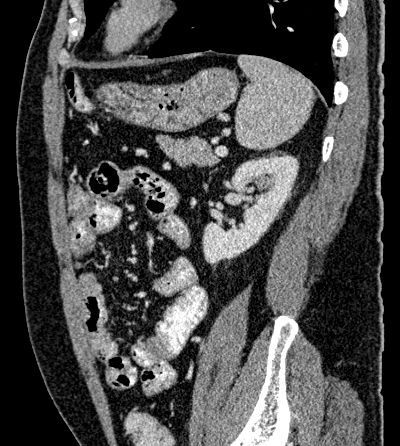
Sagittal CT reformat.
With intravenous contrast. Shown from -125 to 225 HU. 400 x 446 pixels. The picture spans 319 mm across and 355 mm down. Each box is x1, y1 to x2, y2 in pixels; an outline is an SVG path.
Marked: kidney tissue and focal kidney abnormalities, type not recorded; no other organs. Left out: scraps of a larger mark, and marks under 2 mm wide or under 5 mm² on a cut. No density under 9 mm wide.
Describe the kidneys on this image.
Left kidney tissue: outline M279 155H292L298 162V170L294 183L282 206L278 210L271 225L258 241L234 258H225L214 263L206 260L204 254L205 229L211 223L219 225L227 231L232 229H241L244 225L245 208L249 205L251 201H253L265 191L260 186L254 183L246 186L250 188L249 190L238 191L233 183V177L239 166L251 160Z.
The left kidney shows no marked abnormality here.